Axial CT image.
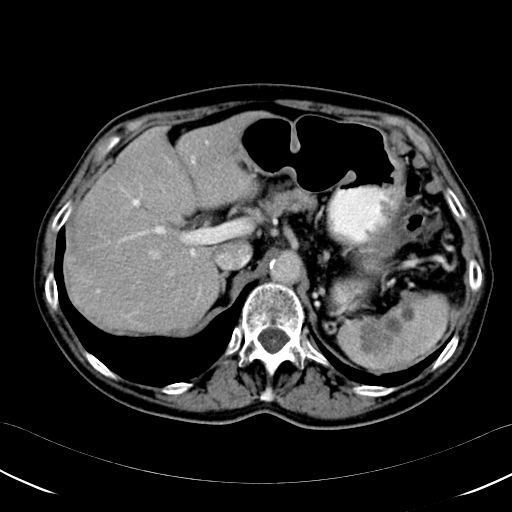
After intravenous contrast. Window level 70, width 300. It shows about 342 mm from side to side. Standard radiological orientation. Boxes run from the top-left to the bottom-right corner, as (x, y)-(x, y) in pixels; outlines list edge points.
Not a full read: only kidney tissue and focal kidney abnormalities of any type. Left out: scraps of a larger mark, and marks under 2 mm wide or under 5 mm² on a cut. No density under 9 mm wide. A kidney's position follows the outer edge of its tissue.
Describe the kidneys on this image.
This slice is less than 3 cm above the level of the kidneys and shows no kidney.